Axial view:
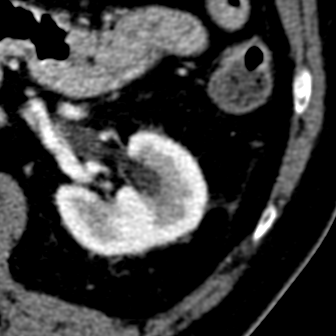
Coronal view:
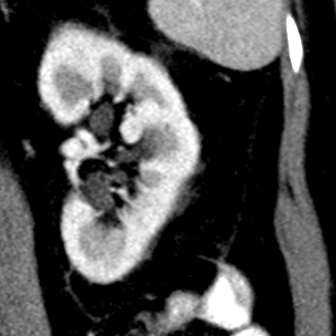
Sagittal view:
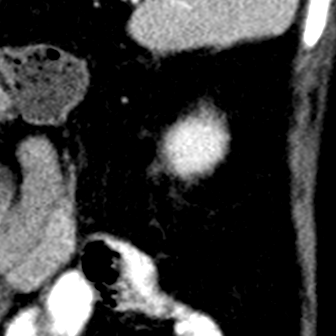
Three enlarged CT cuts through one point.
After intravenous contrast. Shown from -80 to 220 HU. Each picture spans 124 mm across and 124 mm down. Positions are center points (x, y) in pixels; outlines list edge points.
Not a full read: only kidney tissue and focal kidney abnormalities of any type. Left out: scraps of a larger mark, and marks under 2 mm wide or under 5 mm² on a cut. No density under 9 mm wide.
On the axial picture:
Left kidney tissue: outline (141, 130) (152, 130) (164, 134) (166, 138) (177, 142) (179, 146) (186, 149) (188, 153) (194, 157) (196, 166) (200, 169) (202, 178) (206, 181) (206, 211) (202, 214) (200, 224) (196, 226) (193, 232) (189, 233) (185, 238) (173, 241) (166, 246) (149, 249) (145, 251) (144, 254) (140, 255) (106, 256) (95, 254) (93, 251) (85, 248) (80, 242) (72, 238) (68, 228) (64, 226) (60, 212) (56, 208) (56, 191) (61, 186) (75, 184) (88, 189) (103, 201) (112, 201) (119, 189) (128, 185) (132, 185) (141, 192) (149, 192) (156, 183) (153, 175) (145, 169) (140, 169) (127, 154) (127, 142) (131, 135); the slice crosses its interpolar region.
No focal abnormality is marked in the left kidney on this image.
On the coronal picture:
Left kidney tissue: outline (68, 27) (79, 28) (114, 38) (126, 48) (147, 56) (163, 68) (179, 92) (186, 108) (187, 115) (194, 124) (199, 142) (199, 155) (194, 173) (180, 192) (173, 205) (170, 216) (153, 239) (145, 256) (129, 273) (117, 281) (107, 284) (92, 282) (82, 275) (71, 263) (64, 246) (61, 231) (63, 210) (68, 200) (74, 194) (79, 194) (100, 211) (106, 213) (110, 220) (115, 220) (120, 215) (121, 210) (132, 198) (136, 188) (136, 179) (140, 164) (149, 153) (146, 149) (134, 143) (127, 143) (123, 138) (122, 123) (124, 115) (126, 109) (132, 103) (131, 99) (125, 94) (118, 93) (114, 89) (106, 90) (90, 105) (81, 119) (67, 125) (58, 123) (46, 107) (39, 92) (39, 69) (46, 49) (54, 35) (59, 30).
The left kidney shows no marked lesion here.
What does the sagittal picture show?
Left kidney tissue: outline (195, 117) (216, 118) (227, 136) (227, 142) (220, 159) (209, 170) (200, 175) (183, 177) (179, 176) (171, 166) (167, 156) (167, 142) (171, 133) (180, 124).
The left kidney shows no marked lesion here.